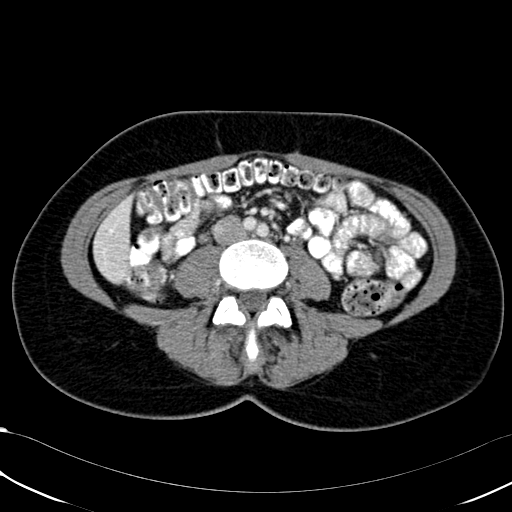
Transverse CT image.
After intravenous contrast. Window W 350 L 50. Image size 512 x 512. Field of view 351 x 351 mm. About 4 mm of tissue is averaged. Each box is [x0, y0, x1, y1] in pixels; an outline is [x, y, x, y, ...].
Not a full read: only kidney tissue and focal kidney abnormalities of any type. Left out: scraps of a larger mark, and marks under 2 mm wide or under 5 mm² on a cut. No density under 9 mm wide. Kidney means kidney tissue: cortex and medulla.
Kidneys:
This slice is less than 3 cm below the level of the kidneys and shows no kidney.